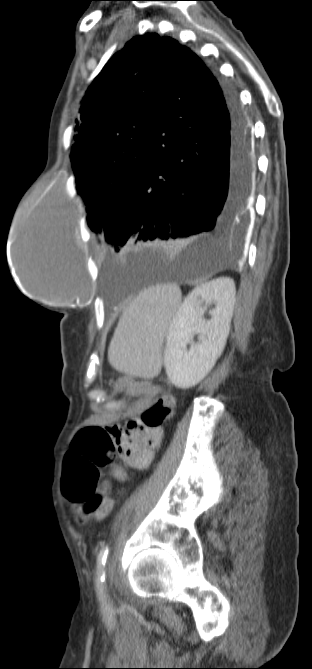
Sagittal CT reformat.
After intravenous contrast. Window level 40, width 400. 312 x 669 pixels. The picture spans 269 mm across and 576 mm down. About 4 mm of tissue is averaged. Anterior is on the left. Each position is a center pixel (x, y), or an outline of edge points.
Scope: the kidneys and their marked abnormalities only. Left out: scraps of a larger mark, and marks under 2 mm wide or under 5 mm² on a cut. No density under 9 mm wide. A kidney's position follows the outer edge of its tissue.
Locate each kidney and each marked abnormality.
Left kidney tissue: outline (223, 276) (231, 277) (234, 280) (236, 287) (235, 309) (233, 311) (227, 344) (215, 365) (197, 385) (189, 389) (176, 388) (169, 381) (164, 365) (164, 351) (173, 318) (177, 313) (178, 307) (181, 302) (195, 287) (200, 286) (203, 283) (212, 279).
7 x 6 mm focal abnormality of the left kidney, at center (203, 303).